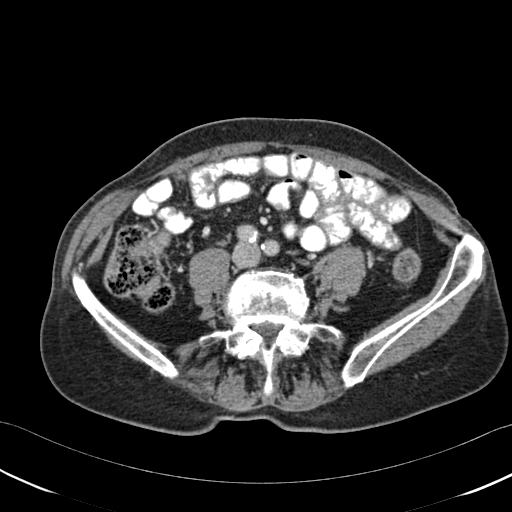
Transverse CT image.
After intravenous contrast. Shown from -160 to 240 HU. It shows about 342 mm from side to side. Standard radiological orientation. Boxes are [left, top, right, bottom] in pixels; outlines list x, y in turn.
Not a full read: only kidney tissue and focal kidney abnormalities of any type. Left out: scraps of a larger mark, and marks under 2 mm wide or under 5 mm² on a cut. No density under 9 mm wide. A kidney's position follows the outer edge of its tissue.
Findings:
No kidney is on this slice, which lies less than 3 cm below the level of the kidneys.